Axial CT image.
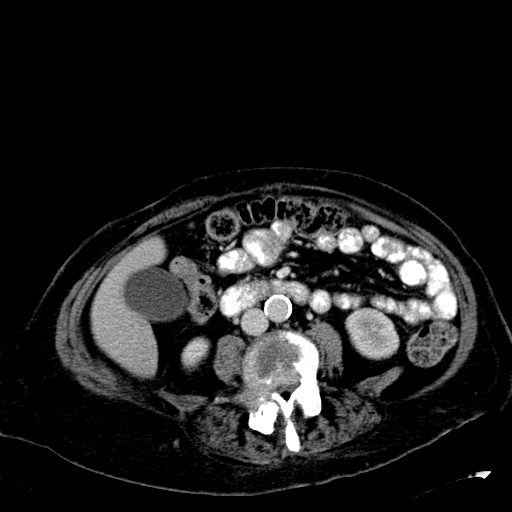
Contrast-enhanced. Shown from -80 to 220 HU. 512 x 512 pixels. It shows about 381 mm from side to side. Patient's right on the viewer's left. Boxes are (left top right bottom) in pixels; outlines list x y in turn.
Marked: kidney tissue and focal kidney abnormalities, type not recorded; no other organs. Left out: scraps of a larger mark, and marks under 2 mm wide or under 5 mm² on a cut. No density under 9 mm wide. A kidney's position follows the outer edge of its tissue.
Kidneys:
The right renal parenchyma is at (180 336 211 371), at the level of its lower third. Left kidney (344 307 401 361), at the level of its lower third.
No focal lesion is recorded in either kidney on this cut.